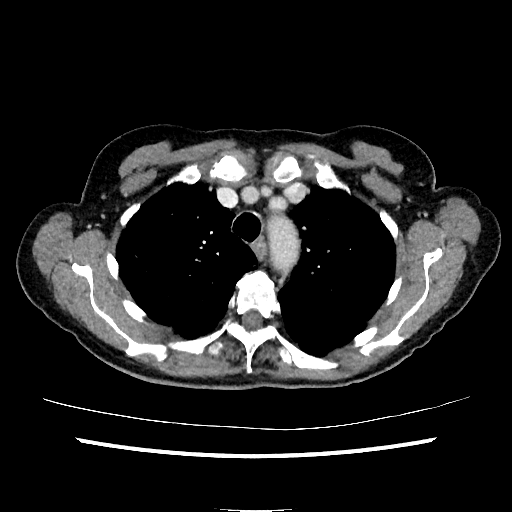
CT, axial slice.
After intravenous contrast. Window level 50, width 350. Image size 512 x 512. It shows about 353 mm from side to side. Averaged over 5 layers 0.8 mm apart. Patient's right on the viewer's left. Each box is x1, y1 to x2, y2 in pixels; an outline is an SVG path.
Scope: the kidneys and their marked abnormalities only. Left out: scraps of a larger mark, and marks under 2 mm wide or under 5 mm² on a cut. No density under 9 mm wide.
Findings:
This slice is roughly 20 cm above the level of the kidneys and shows no kidney.